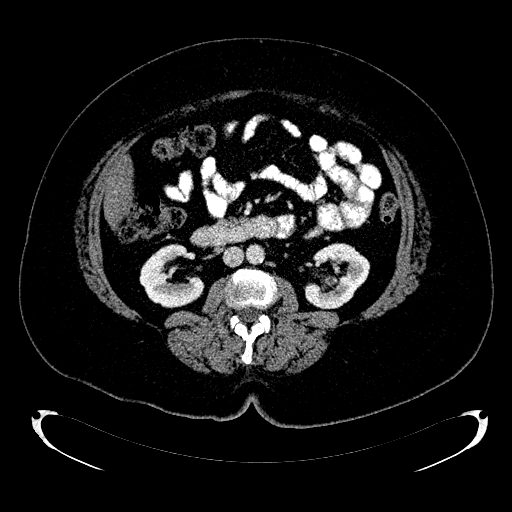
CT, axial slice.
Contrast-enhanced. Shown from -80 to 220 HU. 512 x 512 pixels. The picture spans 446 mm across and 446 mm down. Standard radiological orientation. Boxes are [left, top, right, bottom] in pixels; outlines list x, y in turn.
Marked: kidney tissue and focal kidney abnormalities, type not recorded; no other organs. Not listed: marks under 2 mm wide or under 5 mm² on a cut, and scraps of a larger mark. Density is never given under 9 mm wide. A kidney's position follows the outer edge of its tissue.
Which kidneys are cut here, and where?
The right renal parenchyma is at [138, 243, 205, 310], at the level of its interpolar region. Left kidney [303, 241, 372, 311], at the level of its interpolar region.
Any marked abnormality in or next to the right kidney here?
No. No focal abnormality is marked in the right kidney on this image.
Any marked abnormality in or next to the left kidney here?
None to list on this cut.